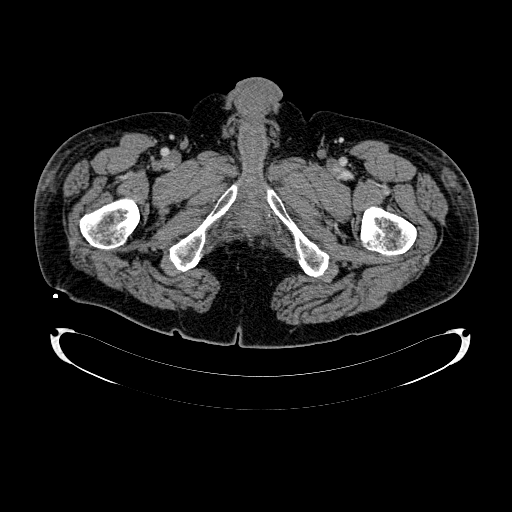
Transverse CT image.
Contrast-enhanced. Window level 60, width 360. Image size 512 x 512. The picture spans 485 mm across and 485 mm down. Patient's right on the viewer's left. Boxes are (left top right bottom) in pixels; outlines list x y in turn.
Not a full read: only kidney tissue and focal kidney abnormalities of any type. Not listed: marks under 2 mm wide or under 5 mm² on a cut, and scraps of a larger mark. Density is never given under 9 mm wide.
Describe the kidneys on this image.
This slice is about 21 cm below the level of the kidneys and shows no kidney.